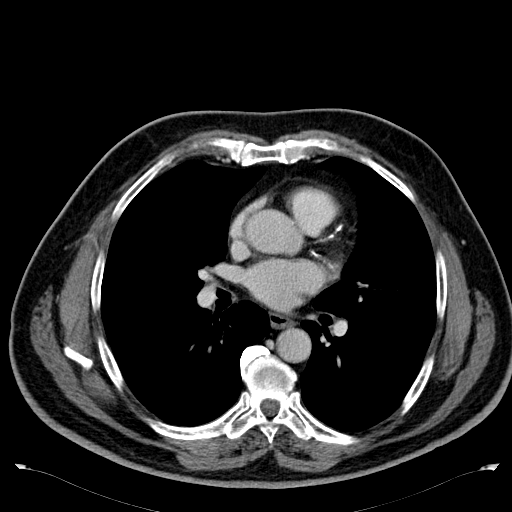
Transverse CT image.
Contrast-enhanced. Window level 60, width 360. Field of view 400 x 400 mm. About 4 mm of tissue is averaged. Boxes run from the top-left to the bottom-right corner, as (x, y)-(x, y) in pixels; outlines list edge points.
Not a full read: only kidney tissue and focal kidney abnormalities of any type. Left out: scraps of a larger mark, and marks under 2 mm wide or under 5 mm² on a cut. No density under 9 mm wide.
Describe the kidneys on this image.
This slice is roughly 13 cm above the level of the kidneys and shows no kidney.